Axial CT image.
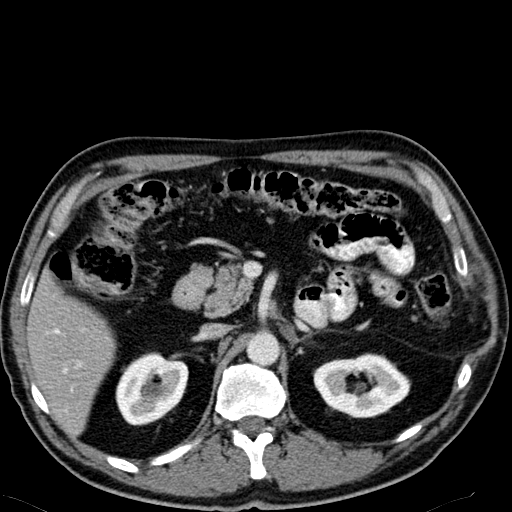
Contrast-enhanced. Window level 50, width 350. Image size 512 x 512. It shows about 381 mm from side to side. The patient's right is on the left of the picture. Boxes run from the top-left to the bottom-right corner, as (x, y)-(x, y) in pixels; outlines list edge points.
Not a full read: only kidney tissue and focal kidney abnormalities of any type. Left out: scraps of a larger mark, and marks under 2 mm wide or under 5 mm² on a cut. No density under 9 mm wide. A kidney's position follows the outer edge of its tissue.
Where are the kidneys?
Right kidney tissue: outline (153, 353) (160, 355) (165, 360) (181, 361) (185, 364) (188, 368) (187, 386) (185, 387) (184, 394) (181, 397) (179, 403) (175, 407) (173, 407) (168, 413) (166, 413) (163, 417) (157, 419) (156, 421) (148, 423) (139, 423) (138, 425) (133, 425) (132, 423) (126, 421) (121, 413) (120, 407) (118, 406) (118, 384) (120, 383) (125, 371) (128, 369) (129, 366) (132, 365) (134, 361) (140, 359) (141, 357) (152, 355), cut through its upper pole. Left kidney tissue: outline (363, 355) (382, 356) (390, 361) (392, 365) (407, 379) (407, 381) (410, 384) (410, 388) (407, 395) (399, 403) (395, 404) (391, 409) (389, 409) (386, 413) (376, 415) (375, 417) (359, 418) (352, 417) (351, 415) (333, 409) (329, 406) (321, 396) (320, 392) (317, 390) (316, 385) (314, 384) (314, 372) (324, 364) (328, 363) (329, 361) (355, 359) (356, 357).
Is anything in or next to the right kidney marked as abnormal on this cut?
No. No lesion is recorded in the right kidney on this cut.
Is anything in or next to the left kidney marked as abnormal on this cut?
None to list on this cut.